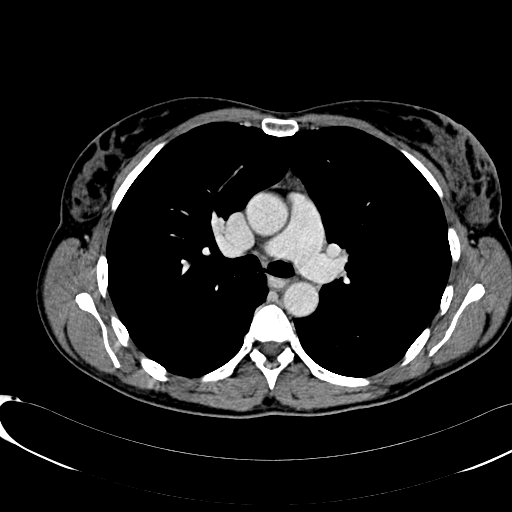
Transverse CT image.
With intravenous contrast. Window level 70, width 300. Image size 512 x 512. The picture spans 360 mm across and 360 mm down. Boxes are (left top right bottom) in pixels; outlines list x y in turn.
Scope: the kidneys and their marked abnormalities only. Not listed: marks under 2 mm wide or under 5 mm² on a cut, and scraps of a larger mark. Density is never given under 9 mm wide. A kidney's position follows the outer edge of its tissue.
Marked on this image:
This slice is roughly 14 cm above the level of the kidneys and shows no kidney.